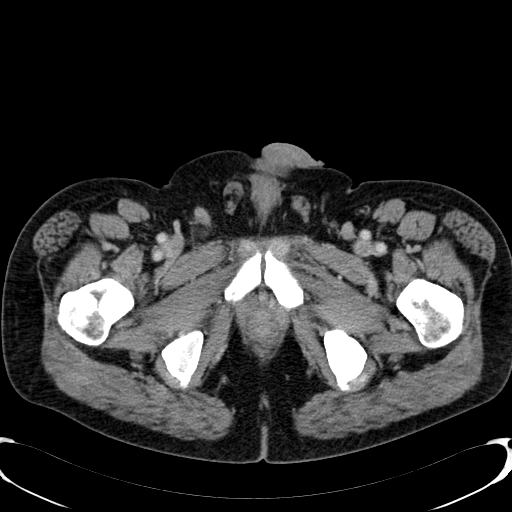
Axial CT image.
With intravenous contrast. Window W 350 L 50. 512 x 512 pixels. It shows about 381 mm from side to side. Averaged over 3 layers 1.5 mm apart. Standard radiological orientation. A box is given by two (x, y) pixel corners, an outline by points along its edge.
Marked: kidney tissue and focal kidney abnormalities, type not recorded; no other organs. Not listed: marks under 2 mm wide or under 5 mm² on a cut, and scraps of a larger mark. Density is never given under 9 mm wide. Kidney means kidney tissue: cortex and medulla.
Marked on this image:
No kidney is on this slice, which lies roughly 21 cm below the level of the kidneys.